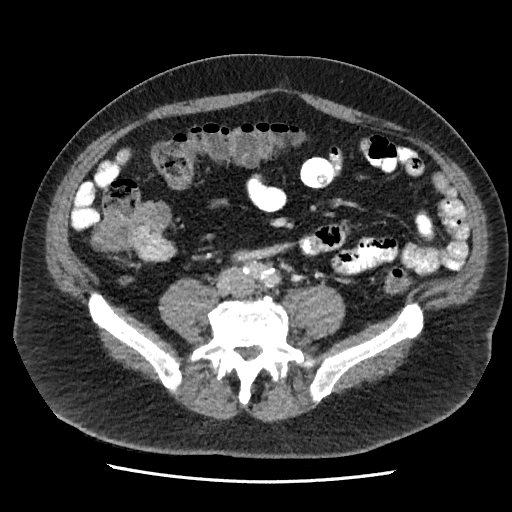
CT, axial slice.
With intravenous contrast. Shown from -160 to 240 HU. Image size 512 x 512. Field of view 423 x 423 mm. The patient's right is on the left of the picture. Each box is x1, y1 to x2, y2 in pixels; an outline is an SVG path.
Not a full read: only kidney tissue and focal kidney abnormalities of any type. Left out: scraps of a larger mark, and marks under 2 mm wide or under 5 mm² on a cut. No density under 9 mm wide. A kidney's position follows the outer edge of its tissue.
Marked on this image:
The slice lies below the level of the kidneys, by less than 3 cm; no kidney tissue is cut.